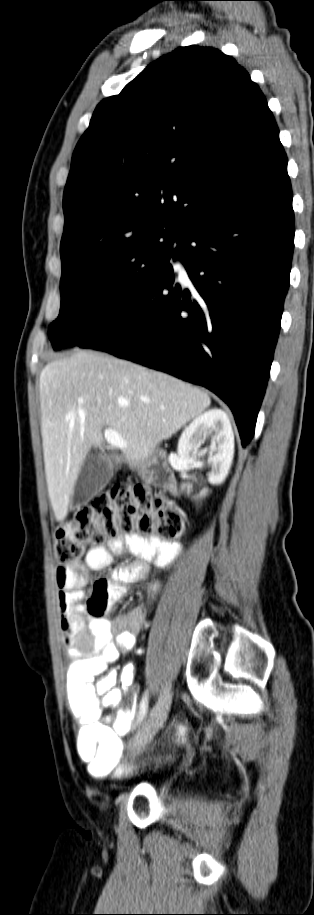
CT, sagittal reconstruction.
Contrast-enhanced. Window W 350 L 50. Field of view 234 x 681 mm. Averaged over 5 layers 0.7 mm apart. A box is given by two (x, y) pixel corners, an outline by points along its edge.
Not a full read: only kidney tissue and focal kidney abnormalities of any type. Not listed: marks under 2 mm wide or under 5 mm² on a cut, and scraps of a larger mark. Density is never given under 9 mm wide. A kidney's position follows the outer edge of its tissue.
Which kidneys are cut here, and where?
Right kidney tissue: (176, 405)-(236, 487).
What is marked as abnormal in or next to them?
No focal abnormality is recorded in the right kidney on this cut.